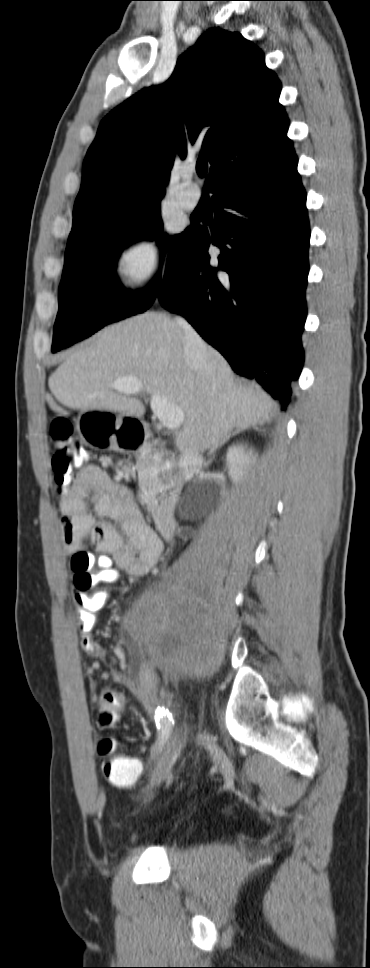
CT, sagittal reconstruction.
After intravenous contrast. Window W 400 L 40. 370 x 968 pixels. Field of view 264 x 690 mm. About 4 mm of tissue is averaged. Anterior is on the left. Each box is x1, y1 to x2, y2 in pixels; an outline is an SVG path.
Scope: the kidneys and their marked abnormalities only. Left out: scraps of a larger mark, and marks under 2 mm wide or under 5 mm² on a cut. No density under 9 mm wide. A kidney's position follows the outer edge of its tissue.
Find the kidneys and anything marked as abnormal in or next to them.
Right kidney tissue: outline M235 445L251 448L254 451V454L252 456V459L249 465L246 468V470L242 476L237 479H233L229 472L226 455L229 449L232 446Z.
The right kidney shows no marked focal abnormality here.